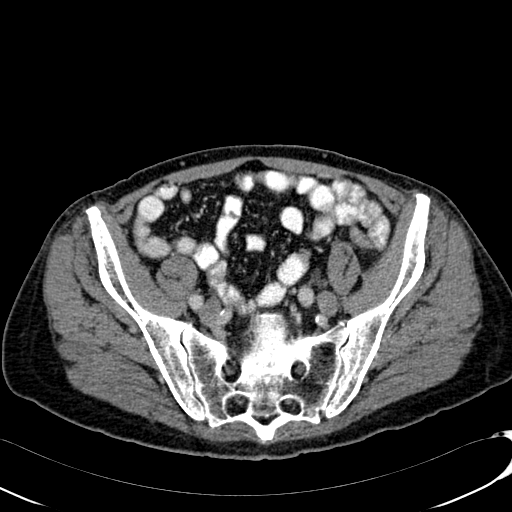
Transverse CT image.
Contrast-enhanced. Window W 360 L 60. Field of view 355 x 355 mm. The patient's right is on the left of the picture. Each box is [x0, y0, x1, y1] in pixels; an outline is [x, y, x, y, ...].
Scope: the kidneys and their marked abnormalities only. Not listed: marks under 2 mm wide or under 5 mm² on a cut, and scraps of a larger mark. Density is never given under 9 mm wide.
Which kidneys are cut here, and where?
No kidney is on this slice, which lies roughly 9 cm below the level of the kidneys.
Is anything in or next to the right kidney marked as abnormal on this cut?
No.
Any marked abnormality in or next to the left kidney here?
No.